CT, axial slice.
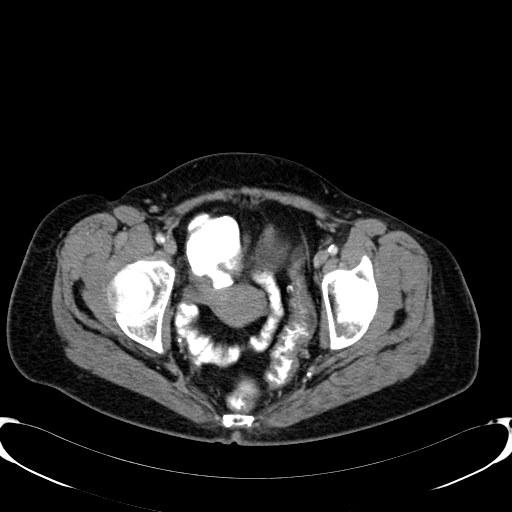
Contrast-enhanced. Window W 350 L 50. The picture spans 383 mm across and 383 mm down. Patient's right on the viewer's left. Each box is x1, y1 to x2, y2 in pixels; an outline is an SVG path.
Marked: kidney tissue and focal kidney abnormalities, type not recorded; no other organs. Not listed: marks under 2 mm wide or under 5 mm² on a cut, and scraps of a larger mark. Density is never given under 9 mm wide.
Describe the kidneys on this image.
This slice is roughly 14 cm below the level of the kidneys and shows no kidney.